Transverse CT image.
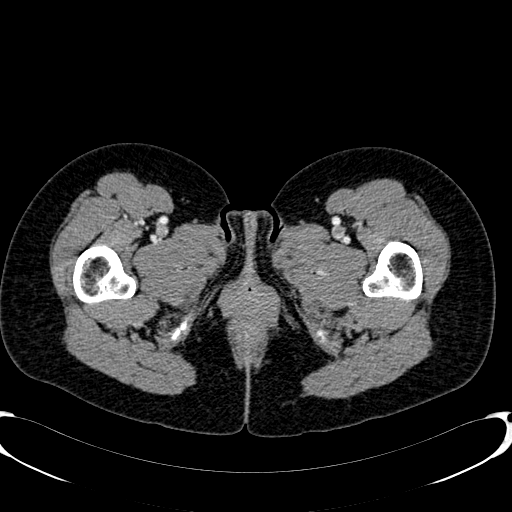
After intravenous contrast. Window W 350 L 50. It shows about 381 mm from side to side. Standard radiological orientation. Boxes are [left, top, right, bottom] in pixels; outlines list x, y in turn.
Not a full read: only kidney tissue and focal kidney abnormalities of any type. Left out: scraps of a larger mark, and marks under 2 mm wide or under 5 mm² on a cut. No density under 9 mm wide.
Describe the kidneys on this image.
No kidney is on this slice, which lies roughly 24 cm below the level of the kidneys.